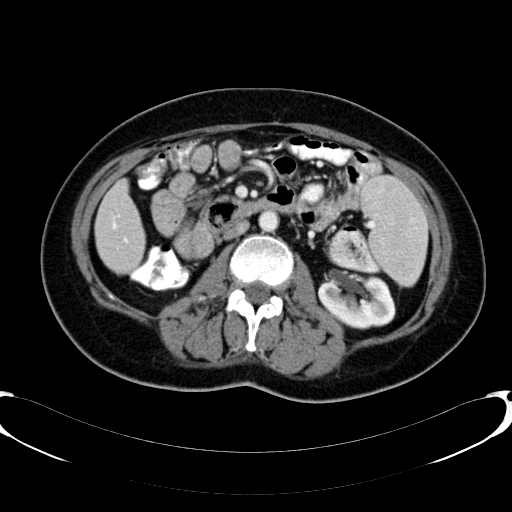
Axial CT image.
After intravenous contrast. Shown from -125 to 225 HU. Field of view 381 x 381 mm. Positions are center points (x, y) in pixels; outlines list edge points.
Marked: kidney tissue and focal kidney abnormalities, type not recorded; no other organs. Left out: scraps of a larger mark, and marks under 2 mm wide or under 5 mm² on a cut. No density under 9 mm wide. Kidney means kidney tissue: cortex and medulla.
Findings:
The right kidney ends at about this level. Left kidney tissue: outline (371, 278) (380, 279) (385, 282) (393, 297) (395, 317) (393, 320) (385, 325) (372, 326) (368, 328) (354, 328) (349, 326) (327, 310) (321, 304) (318, 298) (318, 292) (323, 284) (335, 283) (339, 287) (340, 292) (347, 297) (353, 298) (359, 304) (362, 305) (366, 302) (369, 303) (372, 300) (372, 295) (366, 287) (366, 281); the slice crosses its interpolar region.
No abnormality is recorded in the left kidney on this cut.